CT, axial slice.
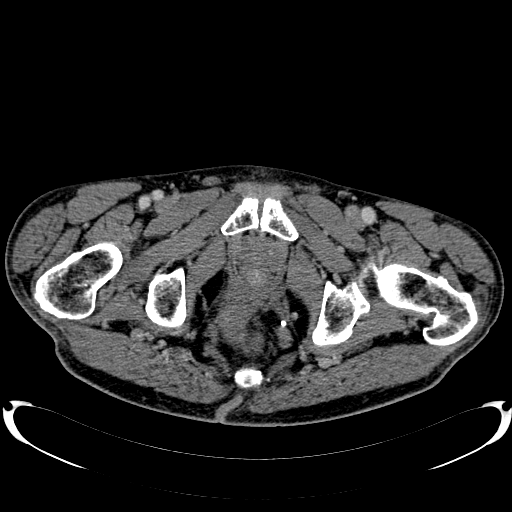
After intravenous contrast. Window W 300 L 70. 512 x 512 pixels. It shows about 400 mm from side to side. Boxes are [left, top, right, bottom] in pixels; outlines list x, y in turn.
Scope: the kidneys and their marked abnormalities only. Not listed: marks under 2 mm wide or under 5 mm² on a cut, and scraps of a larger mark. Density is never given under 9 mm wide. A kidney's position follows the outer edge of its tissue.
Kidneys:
The slice lies below the level of the kidneys, by about 17 cm; no kidney tissue is cut.